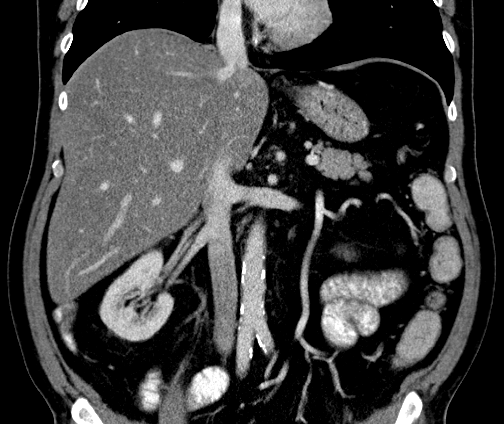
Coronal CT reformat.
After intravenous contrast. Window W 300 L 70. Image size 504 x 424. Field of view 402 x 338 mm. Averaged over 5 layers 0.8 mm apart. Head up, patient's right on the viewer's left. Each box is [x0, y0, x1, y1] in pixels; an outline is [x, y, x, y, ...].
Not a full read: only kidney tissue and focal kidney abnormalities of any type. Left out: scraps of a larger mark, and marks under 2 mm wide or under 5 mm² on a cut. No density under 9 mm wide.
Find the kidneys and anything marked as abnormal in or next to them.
Right kidney tissue: [98, 249, 176, 344]. The left kidney is not seen on this cut.
The right kidney shows no marked focal lesion here.